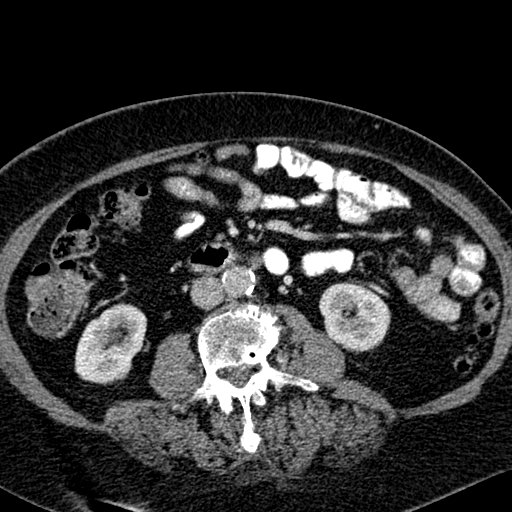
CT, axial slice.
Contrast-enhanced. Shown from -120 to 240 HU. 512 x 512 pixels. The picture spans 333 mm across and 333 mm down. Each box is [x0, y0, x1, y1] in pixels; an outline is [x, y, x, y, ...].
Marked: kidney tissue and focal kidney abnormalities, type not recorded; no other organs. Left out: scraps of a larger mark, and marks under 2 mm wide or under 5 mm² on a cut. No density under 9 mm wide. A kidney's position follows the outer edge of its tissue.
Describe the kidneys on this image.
Right kidney tissue: outline [118, 304, 128, 304, 134, 306, 139, 311, 143, 312, 143, 314, 147, 318, 143, 343, 141, 344, 140, 349, 132, 356, 131, 369, 129, 370, 125, 378, 113, 381, 112, 383, 94, 383, 93, 381, 85, 380, 78, 374, 77, 365, 75, 364, 75, 361, 77, 360, 77, 359, 75, 358, 77, 356, 77, 347, 78, 343, 80, 342, 81, 335, 83, 334, 86, 327, 91, 321, 96, 320, 103, 312, 113, 308], cut through its lower third. Left kidney tissue: outline [338, 283, 360, 284, 368, 291, 371, 291, 373, 294, 380, 297, 381, 300, 384, 301, 384, 303, 386, 304, 387, 308, 389, 309, 389, 327, 387, 328, 386, 335, 384, 336, 380, 344, 373, 347, 369, 351, 352, 351, 351, 349, 347, 349, 342, 344, 337, 343, 330, 335, 327, 334, 326, 324, 324, 323, 324, 316, 321, 314, 319, 303, 326, 289, 330, 288, 332, 284]; the slice crosses its lower third.
No lesion is recorded in either kidney on this cut.